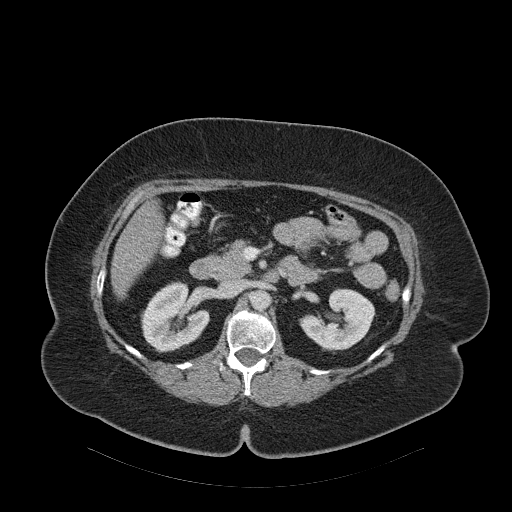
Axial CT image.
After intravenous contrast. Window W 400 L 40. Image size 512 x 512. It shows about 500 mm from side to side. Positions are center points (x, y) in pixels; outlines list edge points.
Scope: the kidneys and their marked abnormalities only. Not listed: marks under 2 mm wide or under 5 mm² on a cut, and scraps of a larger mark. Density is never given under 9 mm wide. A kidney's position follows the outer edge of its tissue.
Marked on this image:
Right kidney tissue: outline (174, 284) (185, 285) (188, 288) (188, 297) (186, 298) (186, 300) (176, 314) (168, 320) (168, 322) (170, 323) (169, 330) (177, 333) (178, 331) (183, 330) (184, 328) (186, 329) (187, 327) (187, 324) (189, 324) (191, 318) (199, 311) (205, 311) (209, 313) (209, 324) (201, 331) (201, 333) (194, 340) (183, 344) (177, 349) (161, 351) (148, 342) (145, 337) (145, 334) (143, 334) (143, 317) (146, 313) (148, 306) (156, 295) (163, 289). Left kidney tissue: outline (339, 289) (353, 290) (353, 292) (365, 298) (371, 304) (373, 304) (375, 315) (366, 334) (353, 345) (350, 346) (348, 349) (328, 349) (322, 347) (313, 340) (306, 333) (302, 327) (301, 321) (303, 318) (313, 316) (324, 323) (325, 326) (330, 324) (338, 324) (337, 327) (342, 330) (346, 325) (346, 322) (344, 320) (344, 311) (341, 308) (336, 311) (330, 306) (329, 303) (332, 292) (337, 291); the slice crosses its interpolar region.
No focal abnormality is recorded in either kidney on this cut.